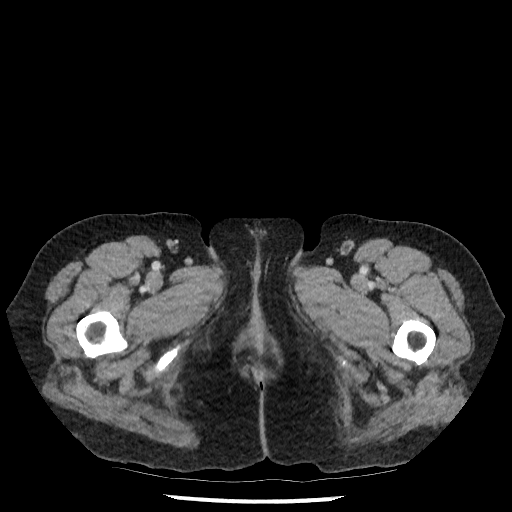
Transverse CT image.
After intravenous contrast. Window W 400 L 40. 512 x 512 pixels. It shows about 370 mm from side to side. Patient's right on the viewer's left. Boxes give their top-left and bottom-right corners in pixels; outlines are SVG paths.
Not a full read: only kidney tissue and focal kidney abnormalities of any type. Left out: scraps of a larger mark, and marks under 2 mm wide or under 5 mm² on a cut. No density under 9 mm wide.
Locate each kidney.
This slice is roughly 21 cm below the level of the kidneys and shows no kidney.
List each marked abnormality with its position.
None.